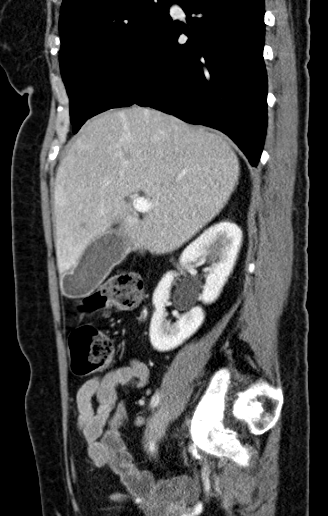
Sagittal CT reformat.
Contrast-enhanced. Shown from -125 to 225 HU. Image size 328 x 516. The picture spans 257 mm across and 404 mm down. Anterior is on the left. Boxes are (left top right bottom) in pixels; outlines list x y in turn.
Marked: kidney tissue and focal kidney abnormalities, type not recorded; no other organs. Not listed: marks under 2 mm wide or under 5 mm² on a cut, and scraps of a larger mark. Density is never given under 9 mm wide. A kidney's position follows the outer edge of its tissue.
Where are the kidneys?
Right kidney tissue: in two parts, outline (167 273 175 274 170 285 169 295 166 300 166 306 164 310 164 315 172 322 175 323 184 315 189 313 191 309 201 306 204 309 204 317 199 327 190 334 178 347 162 351 153 347 150 339 149 327 154 311 153 295 158 284 164 275) and outline (218 222 235 223 241 232 242 240 240 247 235 255 235 264 223 288 214 301 205 302 203 301 202 297 203 288 209 272 217 264 215 262 210 261 210 259 206 255 202 255 198 259 189 262 186 265 180 264 180 261 182 259 181 256 186 248 195 239 205 233).
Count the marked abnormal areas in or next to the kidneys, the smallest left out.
None.
The right kidney shows no marked focal lesion here.